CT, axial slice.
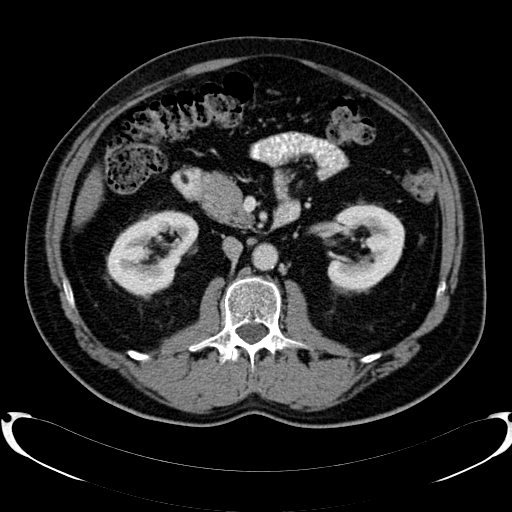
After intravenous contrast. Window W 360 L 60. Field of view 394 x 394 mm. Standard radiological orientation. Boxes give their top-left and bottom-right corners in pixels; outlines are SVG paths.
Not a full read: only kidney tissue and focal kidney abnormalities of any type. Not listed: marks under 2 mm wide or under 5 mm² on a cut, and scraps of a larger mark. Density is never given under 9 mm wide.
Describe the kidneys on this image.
Right kidney tissue: outline M162 212H176L188 215L198 225V236L195 242L182 256L181 260L174 270L175 274L173 280L168 286L151 294L135 295L112 278L109 271L108 259L115 242L123 233L136 223Z. Left kidney tissue: outline M358 206L378 207L388 212L403 226L405 231V238L403 250L397 264L393 269L382 280L368 287L362 289H354L334 281L330 278L328 272L330 264L332 266L336 261L339 263L341 258V263L349 267H360L363 264L370 262L373 258L368 247V241L371 235L370 229L366 225L354 223H342L340 231V223L337 222L336 219V216L342 211L350 207Z, at the level of its middle third.
Focal lesion of the right kidney, at x1=178 y1=227 x2=187 y2=236; seen only at its margin on this cut.
The left kidney shows no marked focal lesion here.